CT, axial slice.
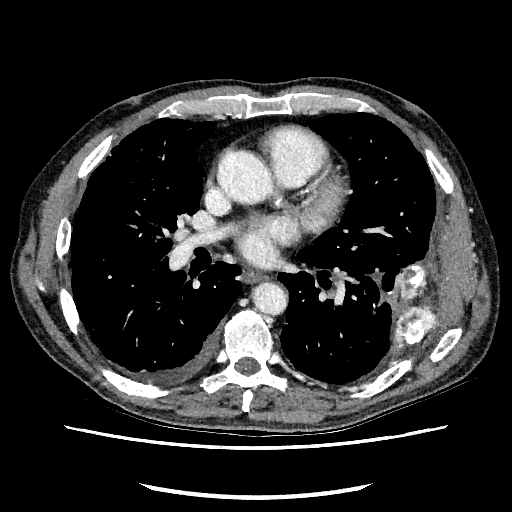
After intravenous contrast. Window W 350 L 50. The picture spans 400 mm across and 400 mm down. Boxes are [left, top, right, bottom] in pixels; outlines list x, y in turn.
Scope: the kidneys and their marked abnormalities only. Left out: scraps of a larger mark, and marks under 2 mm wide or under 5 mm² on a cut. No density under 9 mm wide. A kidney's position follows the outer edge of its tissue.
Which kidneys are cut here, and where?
The slice lies above the level of the kidneys, by about 11 cm; no kidney tissue is cut.
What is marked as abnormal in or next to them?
None.